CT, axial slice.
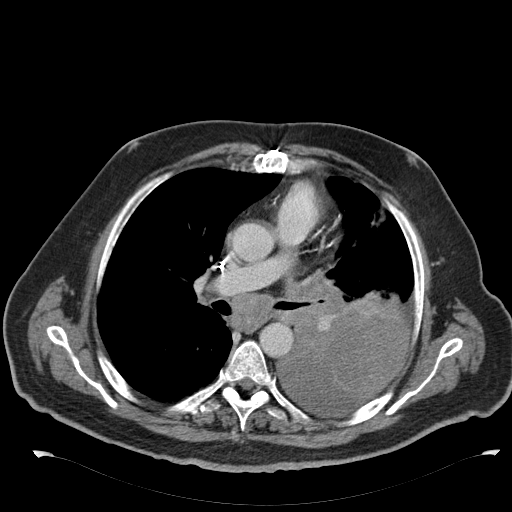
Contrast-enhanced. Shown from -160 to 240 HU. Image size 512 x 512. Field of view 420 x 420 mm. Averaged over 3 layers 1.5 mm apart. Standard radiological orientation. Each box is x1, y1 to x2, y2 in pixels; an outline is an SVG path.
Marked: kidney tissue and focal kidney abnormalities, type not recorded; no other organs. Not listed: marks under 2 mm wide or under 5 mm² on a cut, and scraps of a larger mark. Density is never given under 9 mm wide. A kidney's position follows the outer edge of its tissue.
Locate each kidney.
The slice lies above the level of the kidneys, by about 16 cm; no kidney tissue is cut.
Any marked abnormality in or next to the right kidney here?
No.
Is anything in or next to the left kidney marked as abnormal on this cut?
No.